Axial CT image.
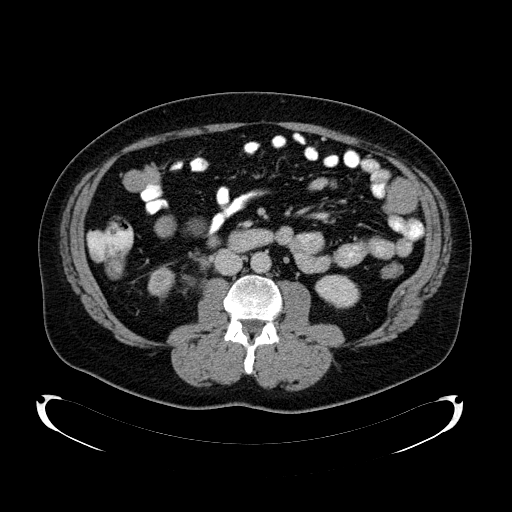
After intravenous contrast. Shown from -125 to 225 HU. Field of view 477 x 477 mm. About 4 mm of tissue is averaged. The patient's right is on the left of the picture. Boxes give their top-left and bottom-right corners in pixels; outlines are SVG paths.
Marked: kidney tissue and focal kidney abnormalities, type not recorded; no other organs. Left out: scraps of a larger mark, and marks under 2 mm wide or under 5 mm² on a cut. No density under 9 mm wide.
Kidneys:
Right kidney tissue: outline M161 267H166L171 270L174 274V282L170 290L166 294L160 296L156 294H153L149 290V281L151 274Z, cut through its lower pole. Left kidney tissue: outline M327 276L345 277L348 278L354 284L356 287L357 300L352 306L344 308L335 305L319 294L317 290L318 284L323 278Z, cut through its lower pole.
[{"finding": "focal abnormality", "kidney": "right", "notes": "seen only at its margin on this cut", "location": "x1=186 y1=274 x2=194 y2=279"}]
No focal abnormality is marked in the left kidney on this image.